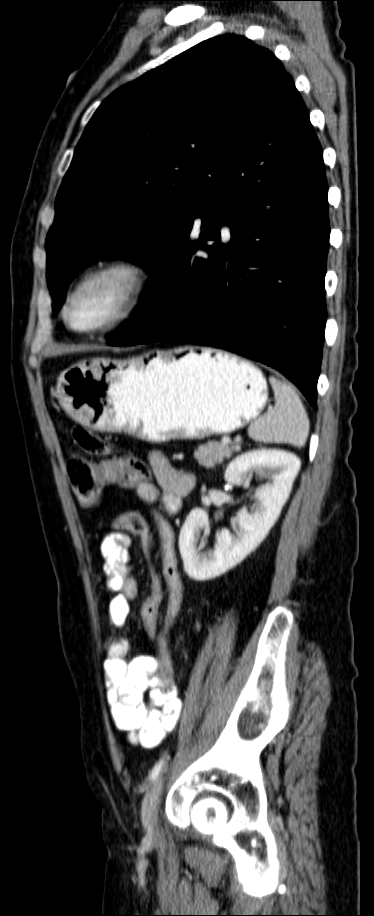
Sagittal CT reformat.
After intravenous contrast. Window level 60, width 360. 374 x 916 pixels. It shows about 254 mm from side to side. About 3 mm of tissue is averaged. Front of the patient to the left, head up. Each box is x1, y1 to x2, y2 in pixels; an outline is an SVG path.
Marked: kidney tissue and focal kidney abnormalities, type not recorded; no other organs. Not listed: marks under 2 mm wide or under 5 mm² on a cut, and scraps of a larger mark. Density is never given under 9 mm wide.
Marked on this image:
Left kidney x1=176 y1=447 x2=303 y2=583.
No focal abnormality is marked in the left kidney on this image.